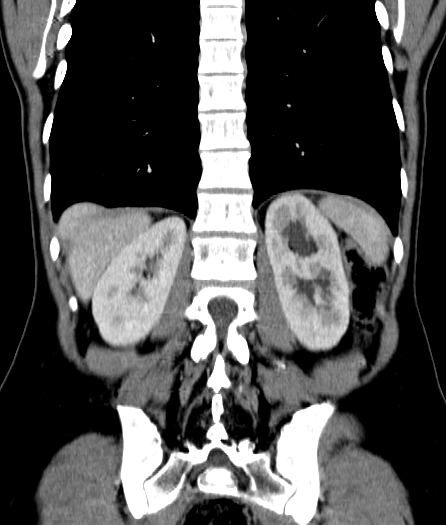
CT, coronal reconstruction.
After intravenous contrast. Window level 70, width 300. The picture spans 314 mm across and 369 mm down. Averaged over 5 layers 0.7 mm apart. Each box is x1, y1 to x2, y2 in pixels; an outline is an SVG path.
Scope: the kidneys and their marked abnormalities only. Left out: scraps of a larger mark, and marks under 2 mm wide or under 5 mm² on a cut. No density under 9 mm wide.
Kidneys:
Right kidney tissue: x1=90 y1=214 x2=188 y2=348. Left kidney x1=263 y1=192 x2=352 y2=353.
No abnormality is recorded in either kidney on this cut.